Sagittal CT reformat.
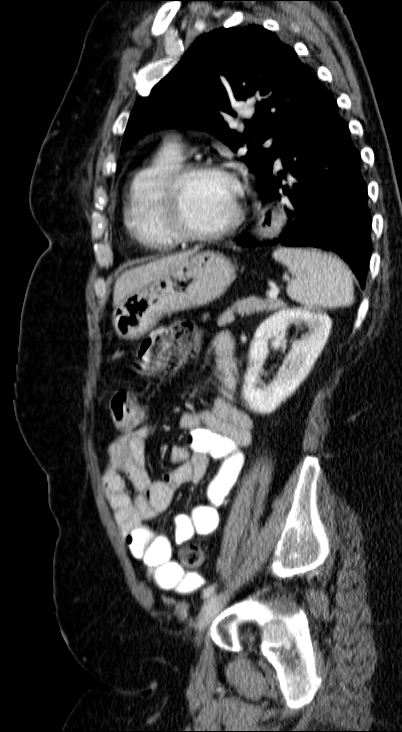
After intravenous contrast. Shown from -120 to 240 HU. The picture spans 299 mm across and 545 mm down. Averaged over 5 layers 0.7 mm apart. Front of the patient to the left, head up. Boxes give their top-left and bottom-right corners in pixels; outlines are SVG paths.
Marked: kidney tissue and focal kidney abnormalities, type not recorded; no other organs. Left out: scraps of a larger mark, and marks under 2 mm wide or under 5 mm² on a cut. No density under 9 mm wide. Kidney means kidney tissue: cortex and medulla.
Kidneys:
The left renal parenchyma is at x1=241 y1=306 x2=334 y2=416.
The left kidney shows no marked lesion here.